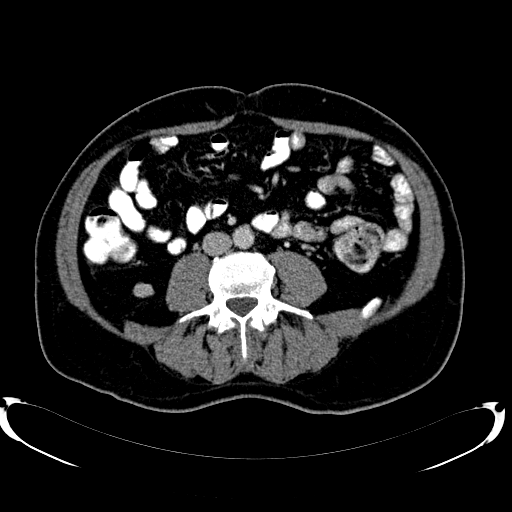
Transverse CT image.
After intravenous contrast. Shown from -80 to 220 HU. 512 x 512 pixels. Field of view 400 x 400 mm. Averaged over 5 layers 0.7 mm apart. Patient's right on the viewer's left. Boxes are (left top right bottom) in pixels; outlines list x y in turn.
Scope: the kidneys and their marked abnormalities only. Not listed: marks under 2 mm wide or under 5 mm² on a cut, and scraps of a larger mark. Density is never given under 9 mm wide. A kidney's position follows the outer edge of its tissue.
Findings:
This slice is less than 3 cm below the level of the kidneys and shows no kidney.